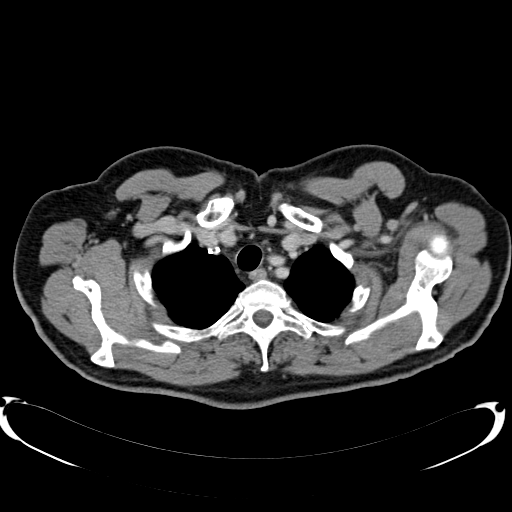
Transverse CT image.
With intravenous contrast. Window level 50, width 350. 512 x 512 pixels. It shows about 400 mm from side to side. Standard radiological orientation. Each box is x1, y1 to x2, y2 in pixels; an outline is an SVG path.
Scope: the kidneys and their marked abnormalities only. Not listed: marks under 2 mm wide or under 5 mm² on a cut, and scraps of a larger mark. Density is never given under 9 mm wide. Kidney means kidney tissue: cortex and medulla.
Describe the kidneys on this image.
This slice is about 21 cm above the level of the kidneys and shows no kidney.